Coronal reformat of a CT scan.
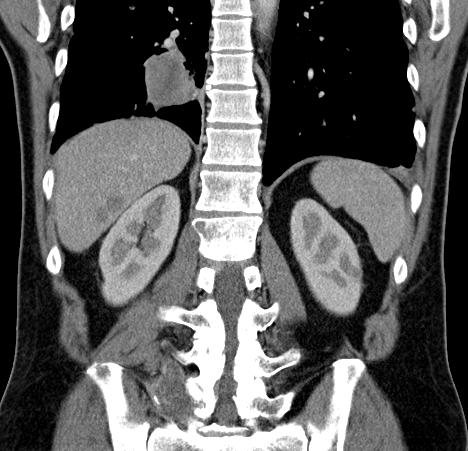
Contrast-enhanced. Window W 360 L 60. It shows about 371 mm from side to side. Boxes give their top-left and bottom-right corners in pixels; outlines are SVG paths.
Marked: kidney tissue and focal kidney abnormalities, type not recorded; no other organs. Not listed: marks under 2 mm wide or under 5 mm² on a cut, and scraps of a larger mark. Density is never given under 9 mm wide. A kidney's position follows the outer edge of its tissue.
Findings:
Right kidney tissue: outline M164 184L174 187L178 192L181 201L179 223L177 232L174 237L173 246L168 256L162 262L155 276L146 288L140 291L132 300L124 304L111 305L104 299L101 286L104 277L99 268V253L103 241L108 233L138 199L152 189Z. Left kidney tissue: outline M300 199H312L324 207L342 227L351 241L356 246L358 256L361 261L362 291L357 303L356 310L350 315L331 313L321 305L309 289L310 283L305 277L303 267L291 243V215L296 203Z.
The left kidney shows no marked lesion here.